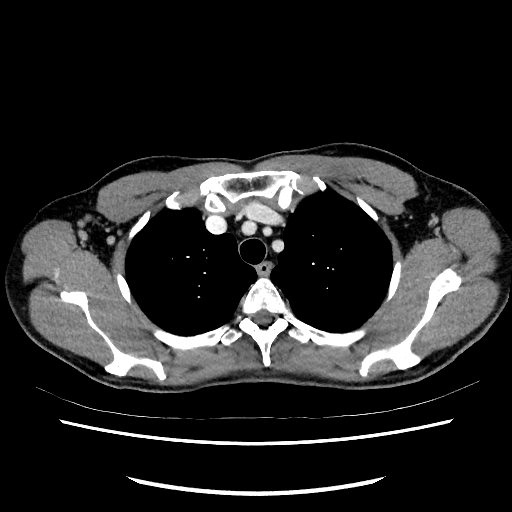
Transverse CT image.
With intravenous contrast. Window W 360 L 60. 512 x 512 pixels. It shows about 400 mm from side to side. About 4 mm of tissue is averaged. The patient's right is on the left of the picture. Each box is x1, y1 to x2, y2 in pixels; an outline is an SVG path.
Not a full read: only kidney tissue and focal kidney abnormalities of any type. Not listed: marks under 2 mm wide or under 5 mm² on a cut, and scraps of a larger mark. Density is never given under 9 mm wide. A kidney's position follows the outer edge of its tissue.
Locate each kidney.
The slice lies above the level of the kidneys, by roughly 24 cm; no kidney tissue is cut.
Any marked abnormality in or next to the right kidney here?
No.
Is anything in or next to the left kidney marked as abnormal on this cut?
No.